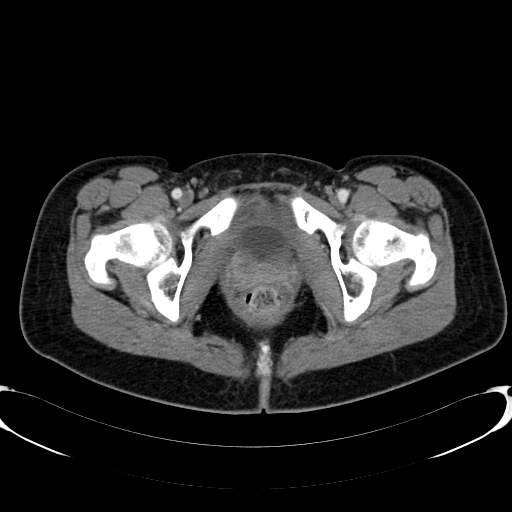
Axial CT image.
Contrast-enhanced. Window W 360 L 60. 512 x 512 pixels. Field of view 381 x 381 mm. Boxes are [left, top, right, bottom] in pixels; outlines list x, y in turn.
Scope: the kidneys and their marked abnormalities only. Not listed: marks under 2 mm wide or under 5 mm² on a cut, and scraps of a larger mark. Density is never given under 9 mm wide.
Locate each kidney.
No kidney is on this slice, which lies roughly 17 cm below the level of the kidneys.
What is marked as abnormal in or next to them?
None.